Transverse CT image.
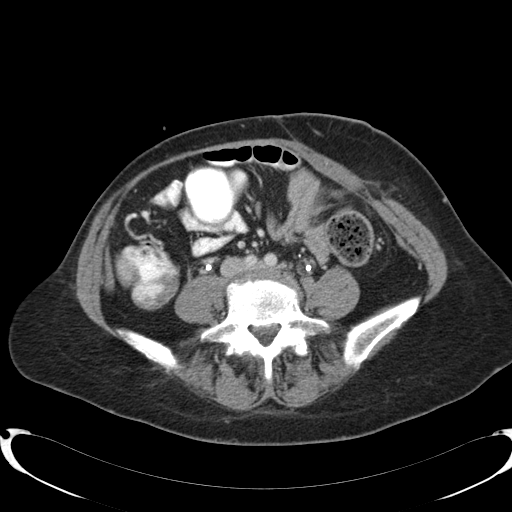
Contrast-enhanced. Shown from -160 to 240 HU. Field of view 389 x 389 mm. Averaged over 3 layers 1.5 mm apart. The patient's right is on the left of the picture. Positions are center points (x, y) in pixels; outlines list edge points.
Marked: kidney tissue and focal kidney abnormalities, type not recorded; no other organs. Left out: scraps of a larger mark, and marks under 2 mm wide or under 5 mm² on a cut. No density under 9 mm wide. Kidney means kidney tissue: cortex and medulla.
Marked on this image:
The slice lies below the level of the kidneys, by about 4 cm; no kidney tissue is cut.